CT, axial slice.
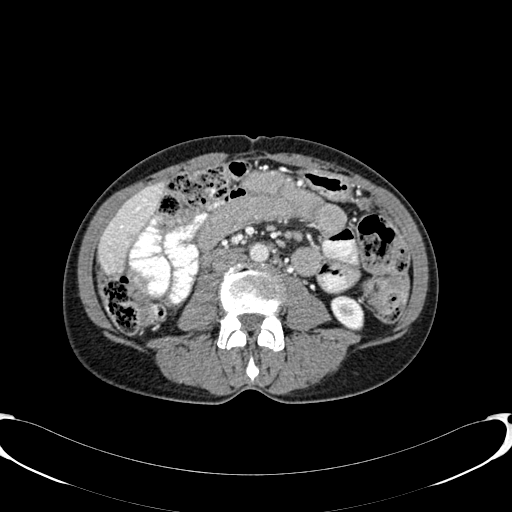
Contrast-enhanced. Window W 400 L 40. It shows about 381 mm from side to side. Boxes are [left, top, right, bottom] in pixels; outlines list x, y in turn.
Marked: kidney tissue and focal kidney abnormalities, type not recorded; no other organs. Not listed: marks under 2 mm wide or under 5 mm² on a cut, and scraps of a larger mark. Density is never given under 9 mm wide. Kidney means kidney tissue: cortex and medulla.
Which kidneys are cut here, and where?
The right kidney is not seen on this cut. Left kidney tissue: [330, 294, 366, 333], at the level of its lower third.
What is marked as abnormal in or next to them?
No lesion is recorded in the left kidney on this cut.